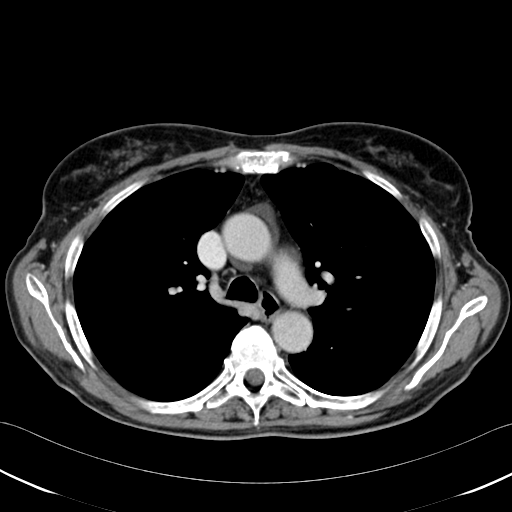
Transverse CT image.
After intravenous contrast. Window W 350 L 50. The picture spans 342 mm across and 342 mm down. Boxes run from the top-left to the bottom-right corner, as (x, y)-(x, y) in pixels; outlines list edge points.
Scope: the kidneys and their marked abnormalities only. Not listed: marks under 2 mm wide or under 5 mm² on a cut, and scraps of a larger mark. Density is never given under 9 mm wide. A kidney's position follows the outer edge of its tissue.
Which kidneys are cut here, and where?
The slice lies above the level of the kidneys, by roughly 17 cm; no kidney tissue is cut.
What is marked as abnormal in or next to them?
None.